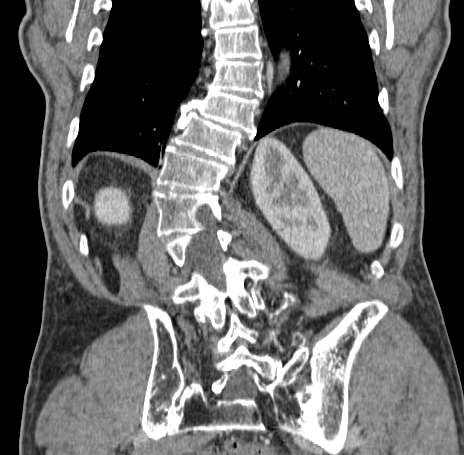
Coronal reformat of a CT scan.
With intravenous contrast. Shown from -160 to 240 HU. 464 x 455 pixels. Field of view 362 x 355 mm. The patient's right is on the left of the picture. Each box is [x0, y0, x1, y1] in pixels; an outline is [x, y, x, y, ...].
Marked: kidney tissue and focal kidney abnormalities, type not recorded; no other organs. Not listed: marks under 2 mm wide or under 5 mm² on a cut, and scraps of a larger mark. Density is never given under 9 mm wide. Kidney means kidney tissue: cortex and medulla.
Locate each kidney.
The right renal parenchyma is at [93, 186, 132, 227]. Left kidney tissue: [249, 136, 333, 261].
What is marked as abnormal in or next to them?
No focal abnormality is recorded in either kidney on this cut.